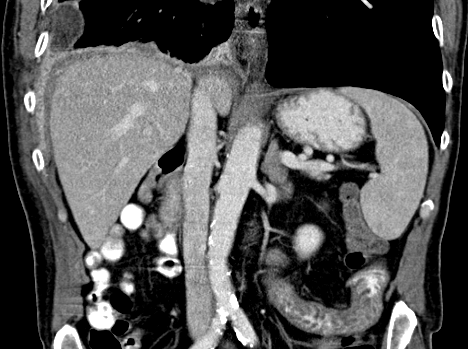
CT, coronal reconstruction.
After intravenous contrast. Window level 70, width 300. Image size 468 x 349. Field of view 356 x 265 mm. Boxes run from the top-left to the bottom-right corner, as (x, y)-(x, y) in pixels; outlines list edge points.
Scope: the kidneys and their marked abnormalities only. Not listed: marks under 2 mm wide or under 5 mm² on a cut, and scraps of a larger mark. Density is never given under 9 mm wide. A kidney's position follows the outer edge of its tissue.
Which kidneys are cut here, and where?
The right kidney is not seen on this cut. Left kidney (293, 222)-(325, 260).
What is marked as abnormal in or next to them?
No focal abnormality is marked in the left kidney on this image.